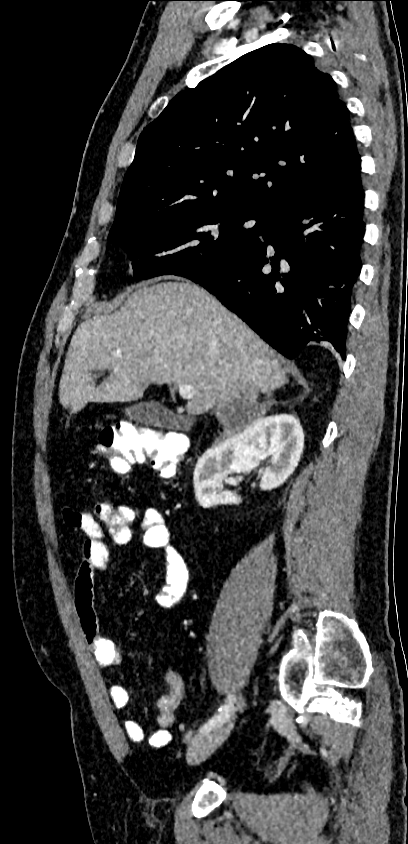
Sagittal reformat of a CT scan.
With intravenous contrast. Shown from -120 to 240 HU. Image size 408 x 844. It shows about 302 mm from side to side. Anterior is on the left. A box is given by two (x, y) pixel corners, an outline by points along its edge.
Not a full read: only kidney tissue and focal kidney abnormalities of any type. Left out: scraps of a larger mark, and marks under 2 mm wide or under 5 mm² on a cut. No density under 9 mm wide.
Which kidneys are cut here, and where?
Right kidney tissue: outline (278, 414) (285, 414) (295, 417) (300, 423) (303, 430) (303, 449) (300, 455) (300, 460) (288, 480) (283, 485) (274, 489) (266, 489) (261, 486) (261, 472) (270, 460) (270, 458) (267, 457) (262, 459) (255, 467) (250, 468) (246, 471) (235, 472) (224, 475) (219, 478) (219, 484) (222, 489) (224, 491) (229, 491) (233, 494) (237, 498) (236, 502) (219, 504) (213, 507) (204, 507) (197, 499) (195, 491) (195, 479) (193, 477) (198, 459) (207, 450) (211, 450) (215, 446) (243, 432) (258, 421).
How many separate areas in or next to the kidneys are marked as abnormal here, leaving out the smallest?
One.
Mass next to the right kidney, 5.2 x 3.4 cm, outline (231, 390) (258, 390) (259, 393) (257, 396) (257, 399) (259, 403) (267, 404) (267, 408) (258, 422) (243, 432) (228, 438) (215, 446) (215, 442) (221, 434) (226, 431) (226, 430) (219, 422) (217, 416) (216, 400) (222, 394); probably arising from the adrenal gland; mean about 50 HU, hypodense to the adjacent parenchyma (175 HU).